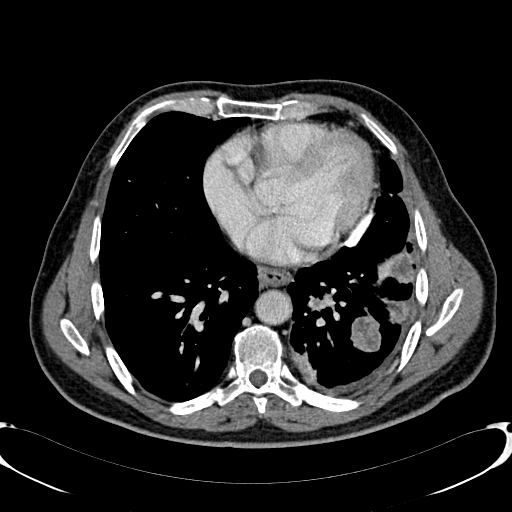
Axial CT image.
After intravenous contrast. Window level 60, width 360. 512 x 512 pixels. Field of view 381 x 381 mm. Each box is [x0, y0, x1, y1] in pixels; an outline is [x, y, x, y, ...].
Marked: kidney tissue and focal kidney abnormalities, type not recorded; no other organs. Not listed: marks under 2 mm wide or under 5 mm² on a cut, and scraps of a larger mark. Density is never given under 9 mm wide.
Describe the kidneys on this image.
This slice is roughly 12 cm above the level of the kidneys and shows no kidney.